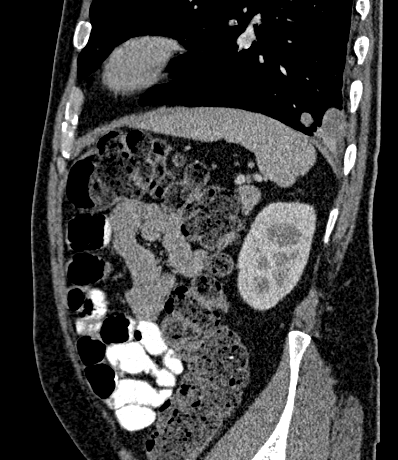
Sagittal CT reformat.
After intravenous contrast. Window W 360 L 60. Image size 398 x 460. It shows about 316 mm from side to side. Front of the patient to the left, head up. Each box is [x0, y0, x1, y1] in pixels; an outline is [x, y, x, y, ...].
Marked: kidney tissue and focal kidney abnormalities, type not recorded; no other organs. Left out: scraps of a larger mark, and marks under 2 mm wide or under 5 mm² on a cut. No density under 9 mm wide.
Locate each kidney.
Left kidney tissue: outline [271, 202, 280, 202, 282, 204, 305, 203, 313, 209, 317, 216, 317, 222, 315, 231, 313, 233, 310, 256, 306, 267, 300, 276, 299, 281, 285, 297, 272, 307, 267, 310, 258, 310, 253, 309, 243, 299, 240, 294, 239, 280, 237, 277, 240, 268, 238, 254, 248, 231, 253, 225, 255, 217, 267, 204].
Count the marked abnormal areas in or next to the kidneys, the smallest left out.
None.
No focal abnormality is marked in the left kidney on this image.